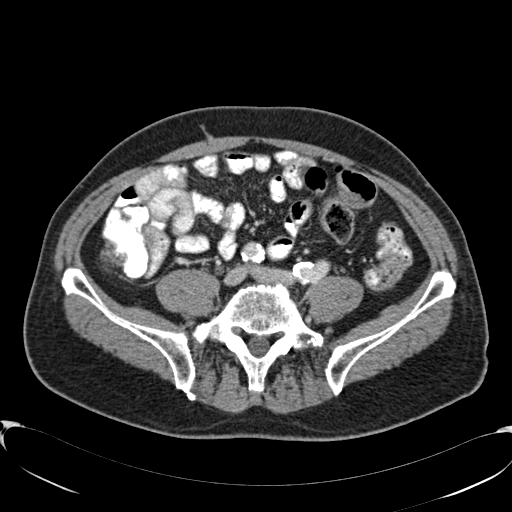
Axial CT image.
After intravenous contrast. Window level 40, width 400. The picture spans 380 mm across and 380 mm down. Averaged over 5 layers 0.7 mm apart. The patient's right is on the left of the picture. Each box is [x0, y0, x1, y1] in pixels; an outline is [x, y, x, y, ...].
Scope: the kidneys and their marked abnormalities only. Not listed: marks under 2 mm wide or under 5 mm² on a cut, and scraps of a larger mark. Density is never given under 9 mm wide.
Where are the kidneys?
No kidney is on this slice, which lies about 6 cm below the level of the kidney.
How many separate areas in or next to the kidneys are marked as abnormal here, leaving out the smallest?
None.